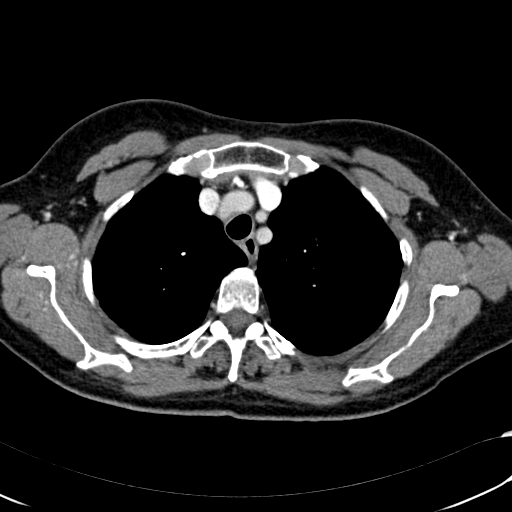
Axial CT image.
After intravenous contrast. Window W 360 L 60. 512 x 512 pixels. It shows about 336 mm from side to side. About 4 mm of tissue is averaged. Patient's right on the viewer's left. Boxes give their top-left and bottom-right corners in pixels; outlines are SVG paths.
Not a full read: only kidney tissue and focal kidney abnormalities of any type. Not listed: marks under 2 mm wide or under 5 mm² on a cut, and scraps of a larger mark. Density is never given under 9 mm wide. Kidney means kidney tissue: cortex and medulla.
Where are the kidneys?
This slice is about 22 cm above the level of the kidneys and shows no kidney.
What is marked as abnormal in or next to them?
None.